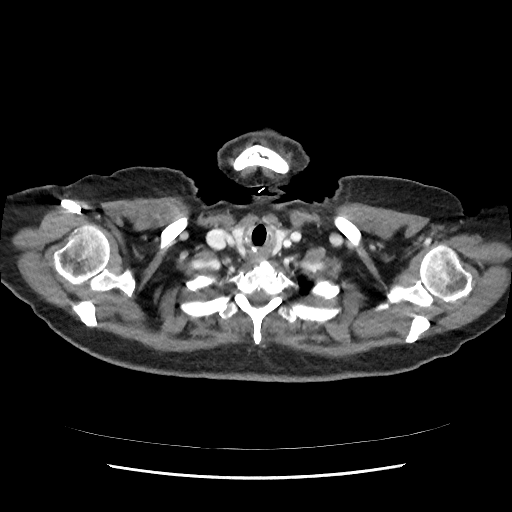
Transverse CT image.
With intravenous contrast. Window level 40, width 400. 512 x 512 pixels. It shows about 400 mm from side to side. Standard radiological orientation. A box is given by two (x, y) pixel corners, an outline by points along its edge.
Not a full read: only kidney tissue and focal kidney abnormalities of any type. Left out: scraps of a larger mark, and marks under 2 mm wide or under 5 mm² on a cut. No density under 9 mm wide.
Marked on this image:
No kidney is on this slice, which lies roughly 21 cm above the level of the kidneys.